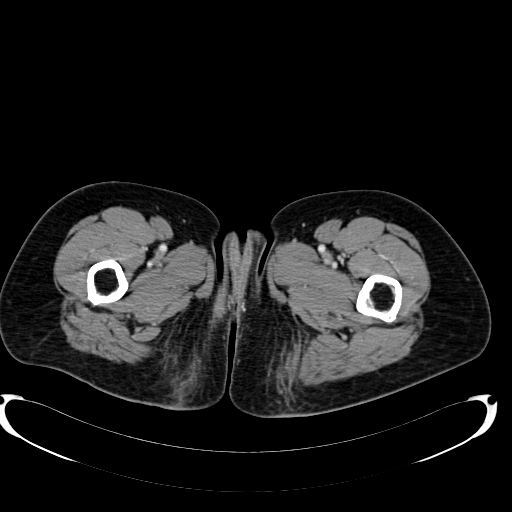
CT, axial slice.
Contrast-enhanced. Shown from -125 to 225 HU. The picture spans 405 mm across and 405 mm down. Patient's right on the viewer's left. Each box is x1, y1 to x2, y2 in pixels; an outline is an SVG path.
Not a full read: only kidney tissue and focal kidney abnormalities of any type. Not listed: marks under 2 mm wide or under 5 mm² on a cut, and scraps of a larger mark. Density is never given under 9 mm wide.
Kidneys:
No kidney is on this slice, which lies roughly 26 cm below the level of the kidney.